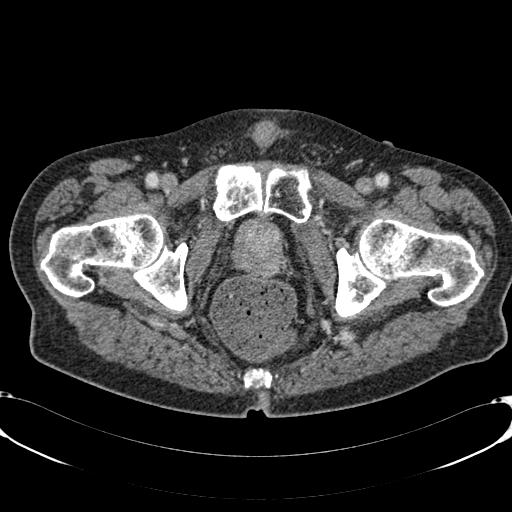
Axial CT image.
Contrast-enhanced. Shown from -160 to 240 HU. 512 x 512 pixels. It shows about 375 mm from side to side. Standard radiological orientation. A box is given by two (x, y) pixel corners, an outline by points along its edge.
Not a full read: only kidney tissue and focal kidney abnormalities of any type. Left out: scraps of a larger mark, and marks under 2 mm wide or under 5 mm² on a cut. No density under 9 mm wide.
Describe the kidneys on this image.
This slice is about 19 cm below the level of the kidneys and shows no kidney.